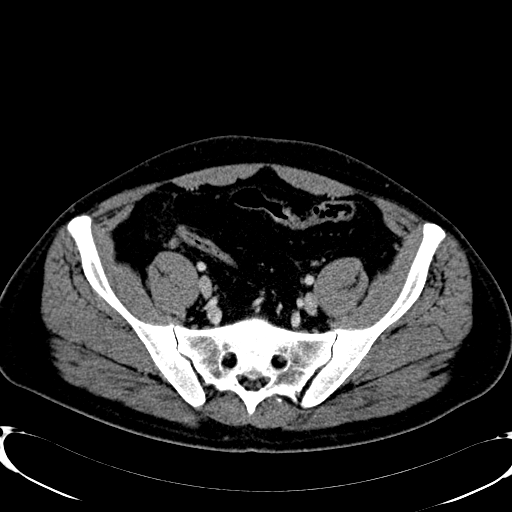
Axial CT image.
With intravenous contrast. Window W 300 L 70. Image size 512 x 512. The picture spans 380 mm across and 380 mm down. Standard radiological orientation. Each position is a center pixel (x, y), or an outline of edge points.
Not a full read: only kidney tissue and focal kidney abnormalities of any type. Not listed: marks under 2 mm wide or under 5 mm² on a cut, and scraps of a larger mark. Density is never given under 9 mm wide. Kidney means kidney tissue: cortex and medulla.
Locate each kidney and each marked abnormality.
The slice lies below the level of the kidneys, by roughly 14 cm; no kidney tissue is cut.